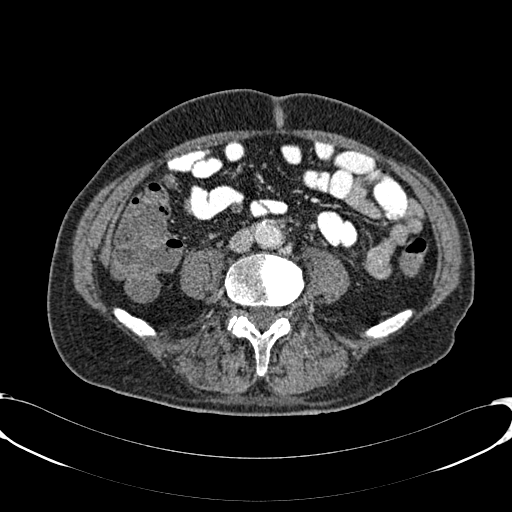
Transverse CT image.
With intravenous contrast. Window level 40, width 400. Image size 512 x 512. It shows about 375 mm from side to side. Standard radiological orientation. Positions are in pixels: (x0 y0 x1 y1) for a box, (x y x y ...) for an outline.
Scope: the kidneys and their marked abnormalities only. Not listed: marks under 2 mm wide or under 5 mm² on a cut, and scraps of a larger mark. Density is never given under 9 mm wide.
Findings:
This slice is about 3 cm below the level of the kidneys and shows no kidney.